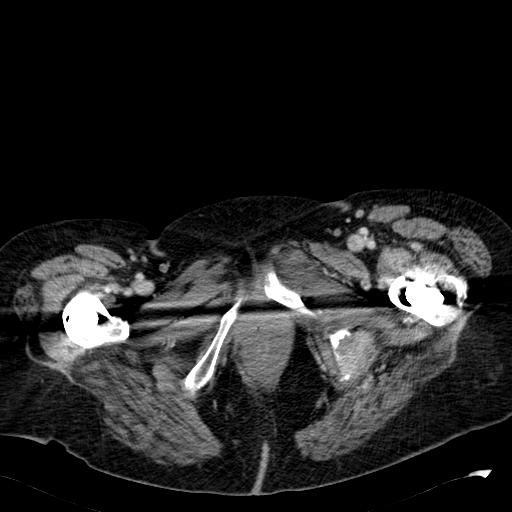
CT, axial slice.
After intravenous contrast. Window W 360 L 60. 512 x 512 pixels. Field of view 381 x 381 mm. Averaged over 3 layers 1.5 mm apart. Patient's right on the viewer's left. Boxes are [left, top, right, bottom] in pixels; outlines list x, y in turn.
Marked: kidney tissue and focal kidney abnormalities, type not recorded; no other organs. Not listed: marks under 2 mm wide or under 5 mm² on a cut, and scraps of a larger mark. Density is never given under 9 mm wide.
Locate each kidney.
No kidney is on this slice, which lies roughly 18 cm below the level of the kidneys.
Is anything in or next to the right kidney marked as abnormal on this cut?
No.
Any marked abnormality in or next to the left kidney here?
No.